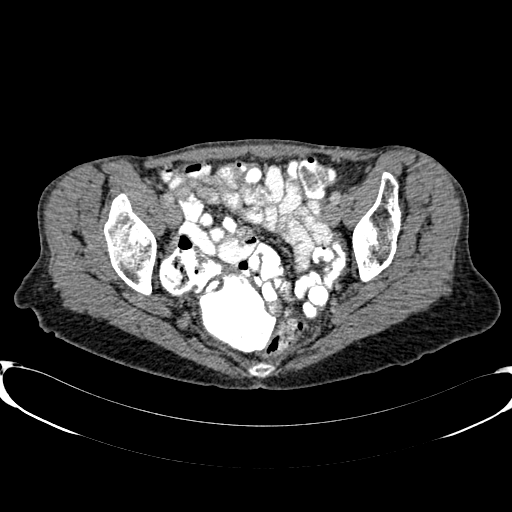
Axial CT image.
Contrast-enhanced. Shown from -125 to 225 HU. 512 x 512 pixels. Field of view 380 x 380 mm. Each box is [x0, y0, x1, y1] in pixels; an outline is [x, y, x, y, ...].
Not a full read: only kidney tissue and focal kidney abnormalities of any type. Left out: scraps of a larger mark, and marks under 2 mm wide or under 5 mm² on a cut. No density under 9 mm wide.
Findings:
The slice lies below the level of the kidneys, by roughly 11 cm; no kidney tissue is cut.